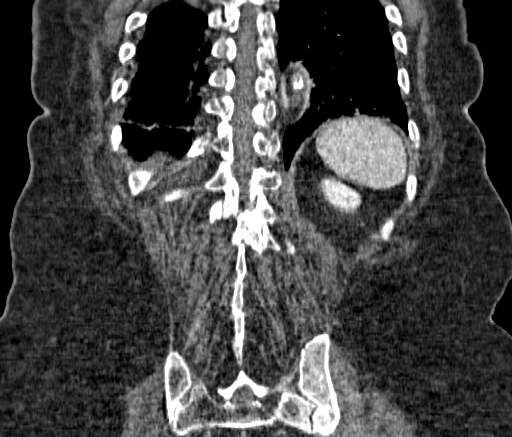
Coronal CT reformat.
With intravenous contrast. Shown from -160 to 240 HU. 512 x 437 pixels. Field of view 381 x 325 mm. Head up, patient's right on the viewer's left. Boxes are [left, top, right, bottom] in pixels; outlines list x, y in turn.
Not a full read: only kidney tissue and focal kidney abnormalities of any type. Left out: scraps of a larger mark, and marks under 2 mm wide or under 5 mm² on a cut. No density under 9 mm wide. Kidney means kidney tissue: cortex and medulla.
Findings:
No right kidney on this image. Left kidney tissue: [319, 177, 363, 214].
No focal lesion is recorded in the left kidney on this cut.